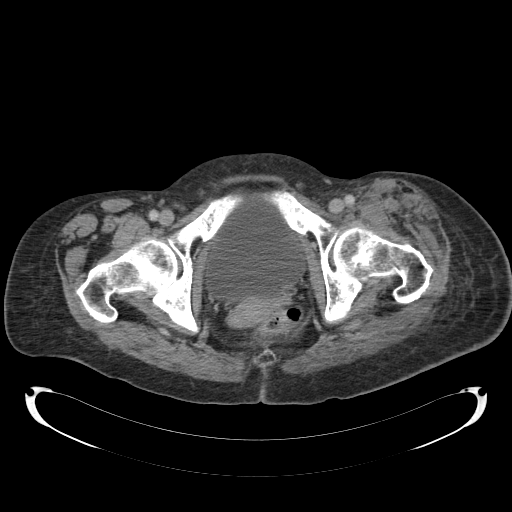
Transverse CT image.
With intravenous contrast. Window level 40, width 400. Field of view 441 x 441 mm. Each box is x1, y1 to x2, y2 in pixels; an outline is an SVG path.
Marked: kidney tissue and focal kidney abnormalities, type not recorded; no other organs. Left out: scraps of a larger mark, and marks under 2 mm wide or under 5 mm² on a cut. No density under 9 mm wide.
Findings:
No kidney is on this slice, which lies roughly 12 cm below the level of the kidneys.